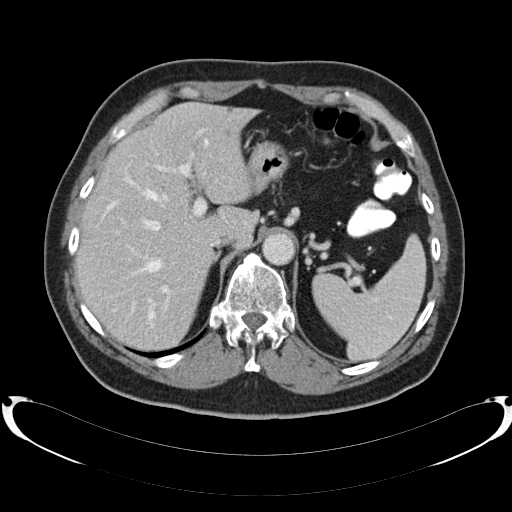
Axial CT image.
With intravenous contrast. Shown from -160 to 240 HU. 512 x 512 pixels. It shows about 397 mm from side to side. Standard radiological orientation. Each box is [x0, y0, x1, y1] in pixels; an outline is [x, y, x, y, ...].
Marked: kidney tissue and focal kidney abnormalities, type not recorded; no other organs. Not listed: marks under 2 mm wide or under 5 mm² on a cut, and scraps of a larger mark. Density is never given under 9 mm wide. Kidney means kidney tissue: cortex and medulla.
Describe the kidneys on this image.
The slice lies above the level of the kidneys, by less than 3 cm; no kidney tissue is cut.